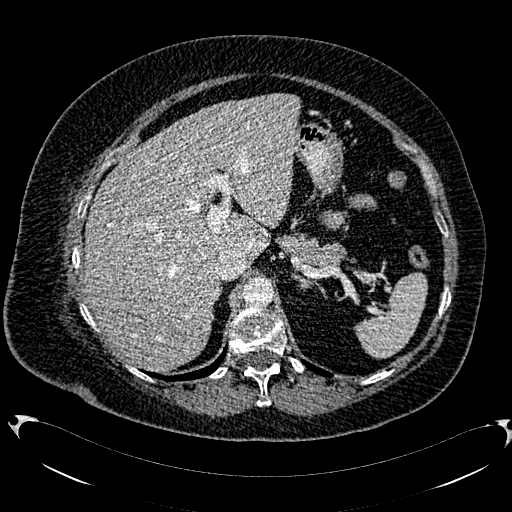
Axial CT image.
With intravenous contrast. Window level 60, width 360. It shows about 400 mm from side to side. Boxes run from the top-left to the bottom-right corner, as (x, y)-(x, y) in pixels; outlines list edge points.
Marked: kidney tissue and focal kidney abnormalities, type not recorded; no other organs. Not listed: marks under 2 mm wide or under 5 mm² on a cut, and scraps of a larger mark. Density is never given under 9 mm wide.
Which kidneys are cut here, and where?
This slice is less than 3 cm above the level of the kidneys and shows no kidney.
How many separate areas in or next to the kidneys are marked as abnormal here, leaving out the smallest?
None.